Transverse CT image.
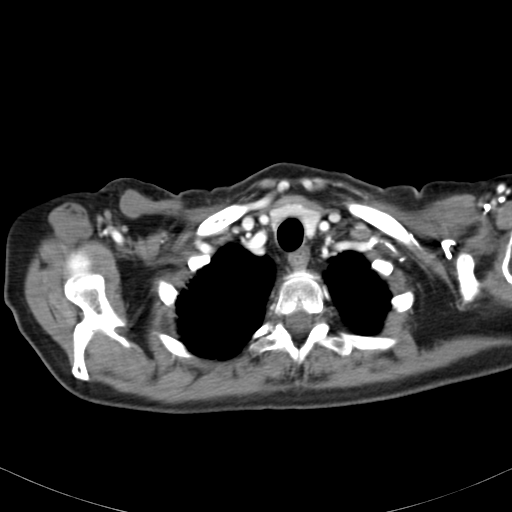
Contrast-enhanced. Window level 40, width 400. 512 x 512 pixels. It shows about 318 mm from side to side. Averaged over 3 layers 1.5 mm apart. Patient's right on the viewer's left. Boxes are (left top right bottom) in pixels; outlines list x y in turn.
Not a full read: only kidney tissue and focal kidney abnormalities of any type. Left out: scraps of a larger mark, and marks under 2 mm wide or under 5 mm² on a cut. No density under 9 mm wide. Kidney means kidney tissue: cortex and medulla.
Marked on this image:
The slice lies above the level of the kidneys, by roughly 23 cm; no kidney tissue is cut.